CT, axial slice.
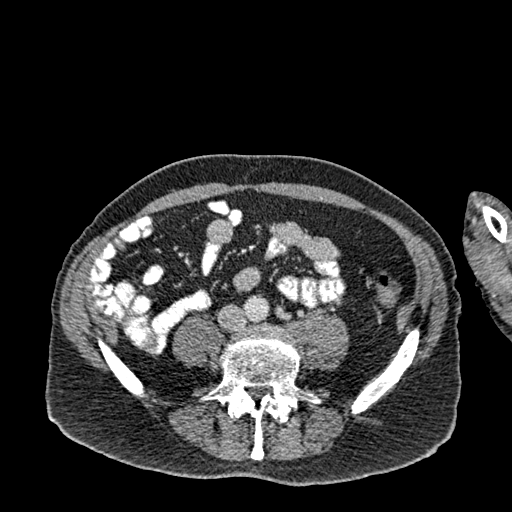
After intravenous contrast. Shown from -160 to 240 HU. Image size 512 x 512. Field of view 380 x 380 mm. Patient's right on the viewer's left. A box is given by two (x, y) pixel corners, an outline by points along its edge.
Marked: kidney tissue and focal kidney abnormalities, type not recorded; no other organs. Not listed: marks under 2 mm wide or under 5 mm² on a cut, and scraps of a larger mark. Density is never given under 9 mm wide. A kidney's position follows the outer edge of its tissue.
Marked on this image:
This slice is less than 3 cm below the level of the kidney and shows no kidney.